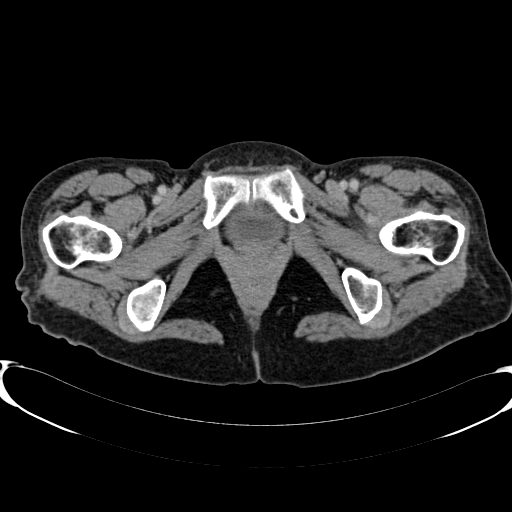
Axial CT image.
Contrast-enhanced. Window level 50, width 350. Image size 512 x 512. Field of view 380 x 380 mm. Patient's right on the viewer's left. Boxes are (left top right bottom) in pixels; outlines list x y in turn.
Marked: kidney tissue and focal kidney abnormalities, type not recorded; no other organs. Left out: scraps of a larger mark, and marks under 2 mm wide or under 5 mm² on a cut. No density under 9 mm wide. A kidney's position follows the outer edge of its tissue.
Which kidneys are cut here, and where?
The slice lies below the level of the kidneys, by roughly 18 cm; no kidney tissue is cut.
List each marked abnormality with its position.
None.